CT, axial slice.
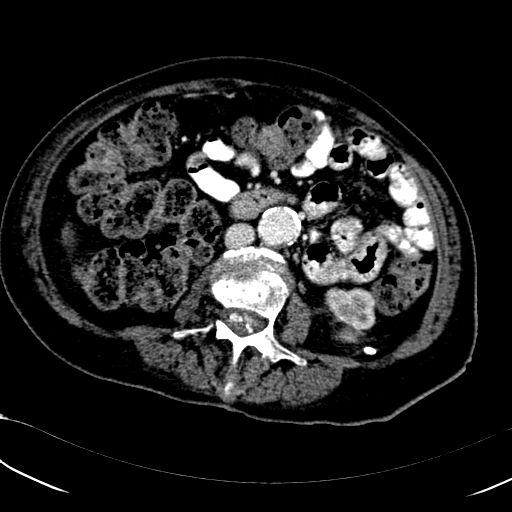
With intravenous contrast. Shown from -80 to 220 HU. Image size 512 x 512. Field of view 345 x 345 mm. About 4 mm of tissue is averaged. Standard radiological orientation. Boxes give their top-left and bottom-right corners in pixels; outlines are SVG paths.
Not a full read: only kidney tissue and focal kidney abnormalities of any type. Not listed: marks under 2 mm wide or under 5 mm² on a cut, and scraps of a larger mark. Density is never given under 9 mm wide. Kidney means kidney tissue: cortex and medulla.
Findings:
No right kidney on this image. The left renal parenchyma is at x1=324 y1=287 x2=377 y2=343; the slice crosses its lower third.
[{"finding": "lesion", "kidney": "left", "notes": "only its edge is cut here", "location": "x1=358 y1=313 x2=369 y2=323"}]